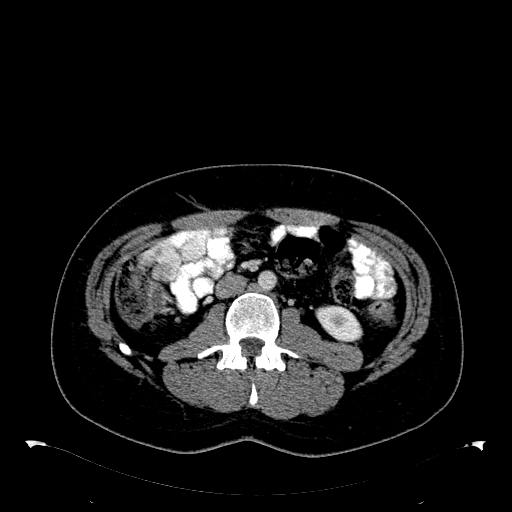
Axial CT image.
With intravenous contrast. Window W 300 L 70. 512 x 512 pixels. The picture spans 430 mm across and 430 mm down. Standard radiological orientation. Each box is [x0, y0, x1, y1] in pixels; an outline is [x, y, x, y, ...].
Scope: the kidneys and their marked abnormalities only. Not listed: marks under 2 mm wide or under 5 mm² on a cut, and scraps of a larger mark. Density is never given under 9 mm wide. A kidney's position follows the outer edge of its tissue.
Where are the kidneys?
This cut lies at the very end of the right kidney. Left kidney [314, 303, 365, 345]; the slice crosses its lower third.
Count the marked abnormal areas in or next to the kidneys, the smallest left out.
None.
No abnormality is recorded in the left kidney on this cut.